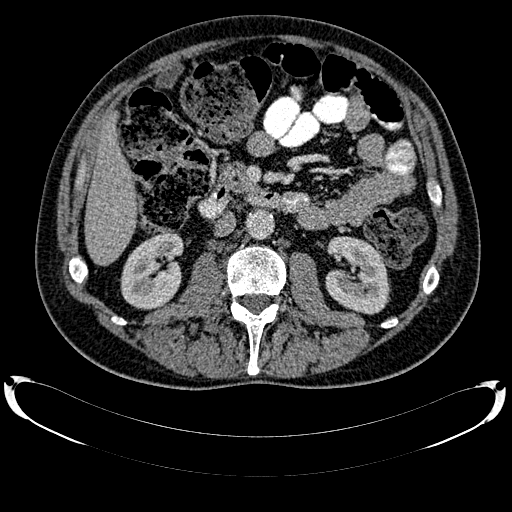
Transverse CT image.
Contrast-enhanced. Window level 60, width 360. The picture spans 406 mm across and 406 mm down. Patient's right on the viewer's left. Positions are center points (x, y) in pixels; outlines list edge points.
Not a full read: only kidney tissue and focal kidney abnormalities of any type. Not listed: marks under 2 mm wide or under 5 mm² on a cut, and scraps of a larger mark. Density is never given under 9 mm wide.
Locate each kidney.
Right kidney tissue: outline (162, 233) (175, 233) (181, 236) (184, 242) (183, 254) (182, 253) (179, 256) (164, 255) (158, 258) (155, 260) (158, 261) (161, 264) (161, 267) (147, 277) (151, 280) (154, 279) (157, 276) (158, 271) (166, 271) (167, 264) (172, 261) (176, 261) (178, 263) (178, 268) (180, 271) (179, 286) (172, 297) (160, 306) (141, 307) (133, 303) (129, 305) (128, 302) (122, 296) (123, 266) (126, 263) (126, 265) (127, 265) (127, 258) (130, 258) (141, 246) (153, 240) (150, 238) (159, 236). Left kidney tissue: outline (339, 236) (354, 237) (364, 241) (376, 250) (385, 264) (389, 288) (388, 302) (381, 311) (374, 315) (362, 314) (354, 310) (348, 309) (336, 302) (329, 296) (327, 292) (326, 276) (328, 271) (330, 270) (342, 270) (347, 275) (348, 278) (354, 283) (356, 283) (359, 280) (360, 270) (353, 261) (349, 262) (343, 257) (331, 256) (329, 254) (329, 242) (334, 237); the slice crosses its interpolar region.
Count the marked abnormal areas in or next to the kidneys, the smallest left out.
None.
No focal abnormality is marked in either kidney on this image.